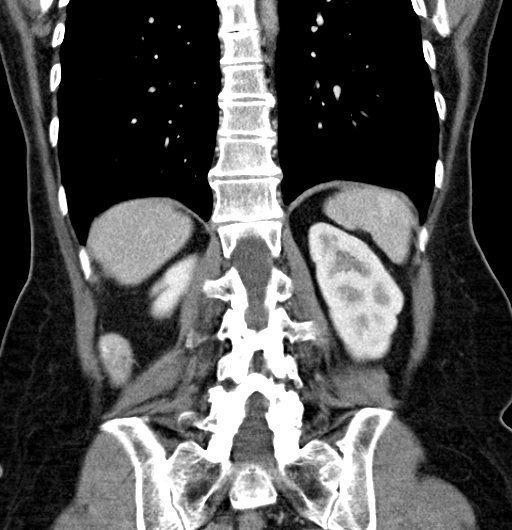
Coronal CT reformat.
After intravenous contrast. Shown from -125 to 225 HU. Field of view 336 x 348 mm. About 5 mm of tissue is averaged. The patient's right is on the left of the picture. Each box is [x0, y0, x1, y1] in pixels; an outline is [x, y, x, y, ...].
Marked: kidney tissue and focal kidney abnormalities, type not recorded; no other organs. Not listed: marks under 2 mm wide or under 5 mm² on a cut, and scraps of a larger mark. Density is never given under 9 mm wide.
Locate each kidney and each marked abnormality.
Right kidney [149, 255, 199, 320]. Left kidney [307, 221, 405, 361].
No focal abnormality is marked in either kidney on this image.